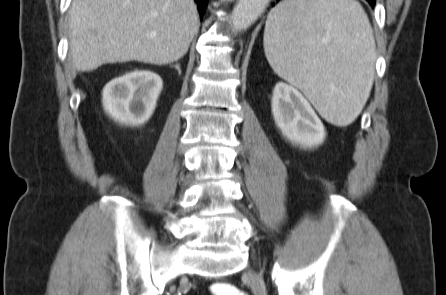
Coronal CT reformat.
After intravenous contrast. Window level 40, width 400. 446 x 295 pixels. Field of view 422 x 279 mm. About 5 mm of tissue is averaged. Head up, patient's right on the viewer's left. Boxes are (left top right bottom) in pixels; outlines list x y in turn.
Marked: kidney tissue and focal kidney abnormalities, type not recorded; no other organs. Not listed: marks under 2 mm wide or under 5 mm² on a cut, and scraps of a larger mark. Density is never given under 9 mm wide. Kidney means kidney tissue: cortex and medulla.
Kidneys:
Right kidney tissue: (102 66 164 129). Left kidney tissue: (270 80 327 149).
[{"finding": "focal lesion", "kidney": "right", "notes": "seen only at its margin on this cut", "location": "(114 85 121 92)"},
{"finding": "focal lesion", "kidney": "right", "size": "18 mm", "density": "about 15 HU inside, lower than the kidney tissue beside it (about 115 HU)", "location": "(128 97 146 117)"}]
The left kidney shows no marked focal lesion here.